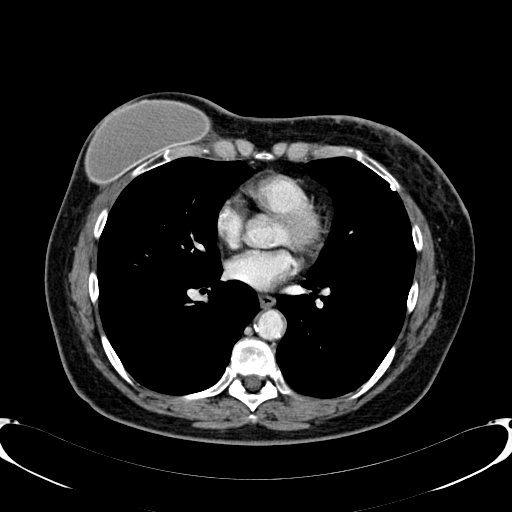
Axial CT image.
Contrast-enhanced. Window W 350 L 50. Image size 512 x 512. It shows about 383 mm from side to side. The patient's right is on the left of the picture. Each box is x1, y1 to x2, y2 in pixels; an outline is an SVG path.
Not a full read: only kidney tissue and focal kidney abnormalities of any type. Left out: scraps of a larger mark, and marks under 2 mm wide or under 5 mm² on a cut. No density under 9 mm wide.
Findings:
No kidney is on this slice, which lies roughly 11 cm above the level of the kidneys.